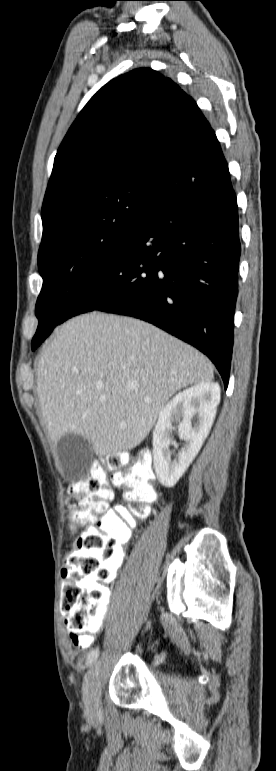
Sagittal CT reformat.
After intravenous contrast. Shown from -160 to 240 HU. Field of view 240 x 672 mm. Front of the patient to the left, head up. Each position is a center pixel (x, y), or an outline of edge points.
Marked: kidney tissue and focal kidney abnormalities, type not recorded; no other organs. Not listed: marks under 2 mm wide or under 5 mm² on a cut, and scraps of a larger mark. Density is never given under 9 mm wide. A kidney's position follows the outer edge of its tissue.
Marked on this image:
Right kidney tissue: outline (206, 382) (215, 382) (219, 384) (221, 389) (221, 399) (220, 403) (217, 406) (217, 413) (213, 421) (211, 430) (201, 445) (198, 455) (188, 466) (188, 468) (180, 478) (176, 486) (162, 486) (157, 479) (156, 473) (153, 468) (153, 431) (157, 419) (160, 412) (167, 406) (166, 404) (170, 402) (173, 396) (176, 396) (185, 389) (192, 387) (194, 384) (204, 384).
No focal lesion is recorded in the right kidney on this cut.